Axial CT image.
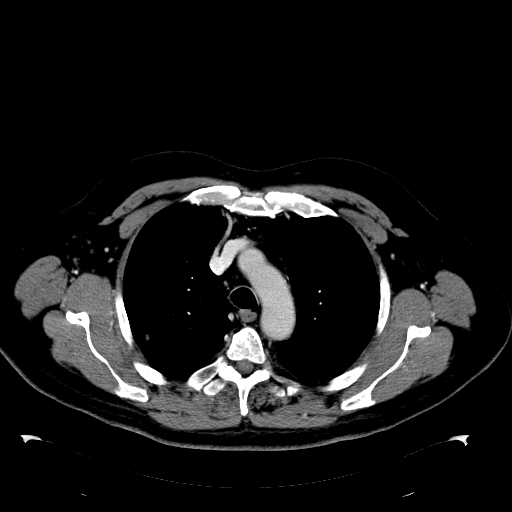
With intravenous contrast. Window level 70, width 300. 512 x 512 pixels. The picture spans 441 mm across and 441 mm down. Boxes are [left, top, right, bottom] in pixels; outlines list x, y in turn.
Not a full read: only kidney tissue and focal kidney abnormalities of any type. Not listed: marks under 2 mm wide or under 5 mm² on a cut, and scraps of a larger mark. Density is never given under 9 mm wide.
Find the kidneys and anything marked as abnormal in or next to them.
The slice lies above the level of the kidneys, by about 18 cm; no kidney tissue is cut.